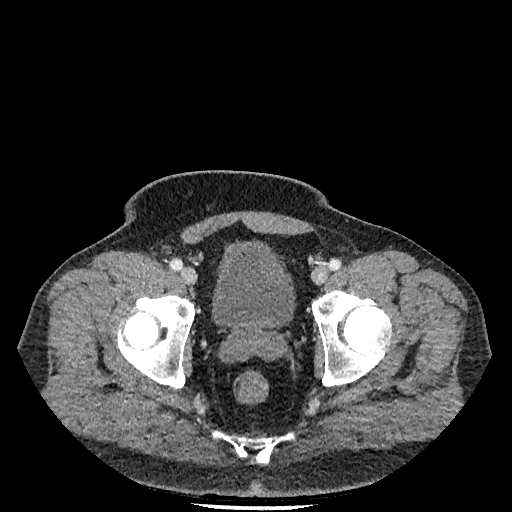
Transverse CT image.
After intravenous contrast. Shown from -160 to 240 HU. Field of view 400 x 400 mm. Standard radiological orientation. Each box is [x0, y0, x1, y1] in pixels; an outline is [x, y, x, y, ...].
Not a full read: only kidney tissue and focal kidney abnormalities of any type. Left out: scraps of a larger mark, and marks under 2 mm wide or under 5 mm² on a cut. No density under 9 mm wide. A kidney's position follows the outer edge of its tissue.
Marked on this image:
No kidney is on this slice, which lies roughly 14 cm below the level of the kidney.